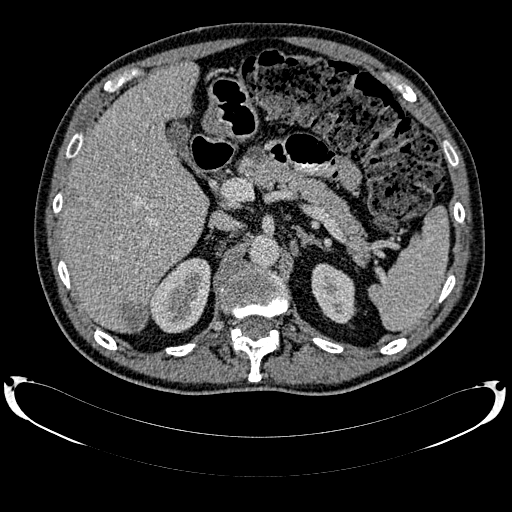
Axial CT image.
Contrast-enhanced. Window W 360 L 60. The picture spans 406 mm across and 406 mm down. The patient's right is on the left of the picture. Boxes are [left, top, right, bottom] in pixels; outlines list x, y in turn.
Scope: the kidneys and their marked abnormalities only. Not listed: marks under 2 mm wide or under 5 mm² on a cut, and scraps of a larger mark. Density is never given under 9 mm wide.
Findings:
The right renal parenchyma is at [150, 257, 213, 335], cut through its upper pole. The left renal parenchyma is at [310, 262, 356, 324], cut through its upper pole.
No focal abnormality is marked in either kidney on this image.